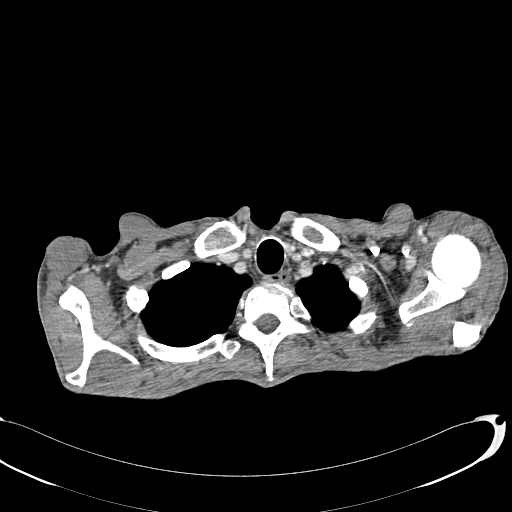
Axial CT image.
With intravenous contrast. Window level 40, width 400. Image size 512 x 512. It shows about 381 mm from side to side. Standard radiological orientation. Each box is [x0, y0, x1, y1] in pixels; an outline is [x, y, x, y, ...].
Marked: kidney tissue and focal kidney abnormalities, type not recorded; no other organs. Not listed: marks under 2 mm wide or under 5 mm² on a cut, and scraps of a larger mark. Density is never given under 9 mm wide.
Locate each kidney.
This slice is about 31 cm above the level of the kidney and shows no kidney.
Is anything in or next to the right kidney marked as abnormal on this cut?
No.
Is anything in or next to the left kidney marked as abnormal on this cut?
No.